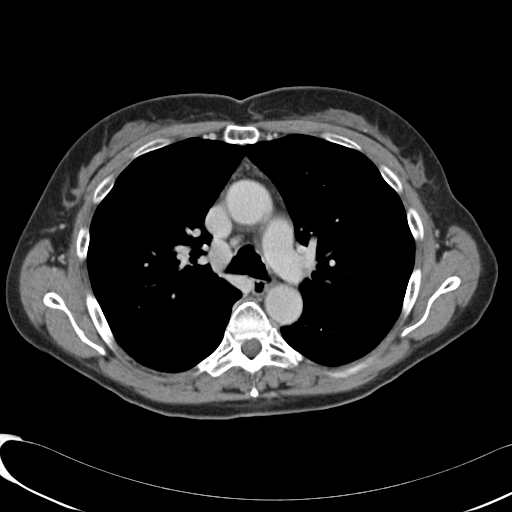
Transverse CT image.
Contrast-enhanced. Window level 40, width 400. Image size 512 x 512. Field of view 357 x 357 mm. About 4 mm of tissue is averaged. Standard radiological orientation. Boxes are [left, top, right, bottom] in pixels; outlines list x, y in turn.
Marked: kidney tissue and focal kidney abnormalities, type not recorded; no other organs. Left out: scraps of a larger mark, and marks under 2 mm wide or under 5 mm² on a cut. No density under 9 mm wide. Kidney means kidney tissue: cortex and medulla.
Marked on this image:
The slice lies above the level of the kidneys, by roughly 17 cm; no kidney tissue is cut.